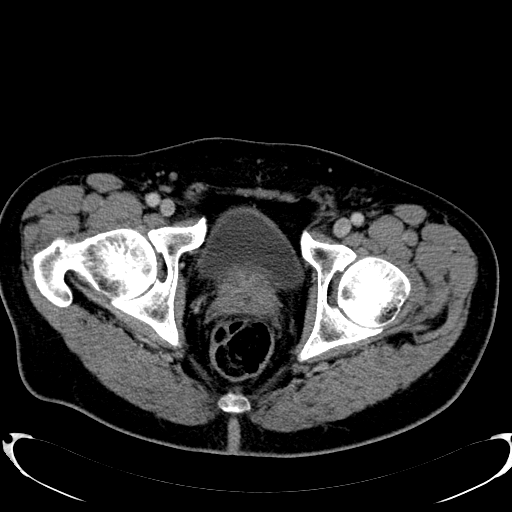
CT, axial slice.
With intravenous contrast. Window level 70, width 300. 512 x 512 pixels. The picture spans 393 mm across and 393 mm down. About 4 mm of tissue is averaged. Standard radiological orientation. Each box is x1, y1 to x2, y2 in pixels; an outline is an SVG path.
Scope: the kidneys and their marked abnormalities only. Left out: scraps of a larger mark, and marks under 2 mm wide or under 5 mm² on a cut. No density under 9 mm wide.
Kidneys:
This slice is roughly 17 cm below the level of the kidneys and shows no kidney.